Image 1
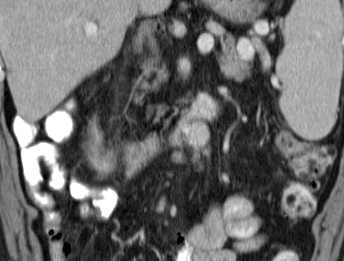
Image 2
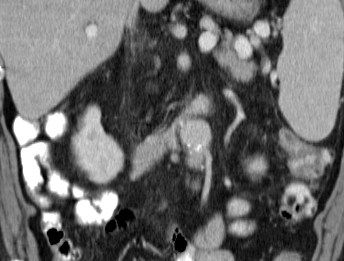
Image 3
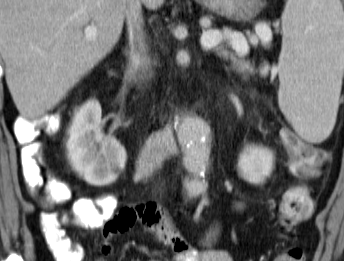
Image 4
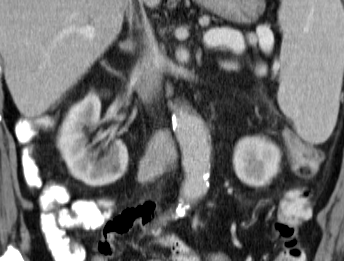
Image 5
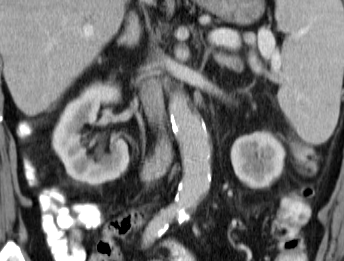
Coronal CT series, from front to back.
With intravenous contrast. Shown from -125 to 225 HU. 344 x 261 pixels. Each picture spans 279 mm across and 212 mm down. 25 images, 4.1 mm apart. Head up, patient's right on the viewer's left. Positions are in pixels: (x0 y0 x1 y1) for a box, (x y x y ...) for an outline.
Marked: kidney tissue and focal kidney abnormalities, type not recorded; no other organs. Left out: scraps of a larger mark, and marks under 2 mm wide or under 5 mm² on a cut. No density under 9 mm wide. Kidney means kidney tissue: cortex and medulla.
Right kidney: first seen on image 1. The left kidney comes into view on image 2. On image 1, right kidney (86 126 116 175). 7 by 6 mm focal abnormality of the right kidney, medial lower pole, on images 3 to 4, widest on image 3 at (112 165 123 175).
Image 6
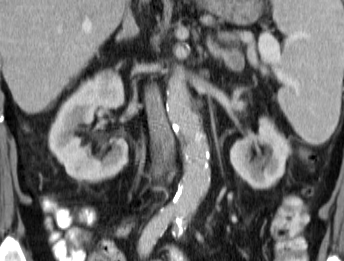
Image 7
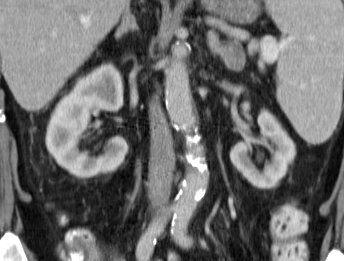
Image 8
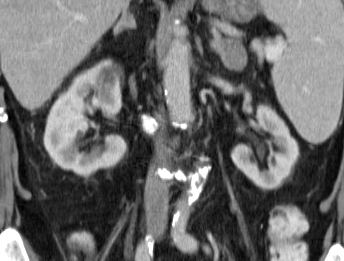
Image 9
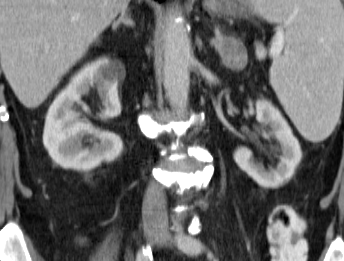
Image 9: right kidney outline (100 56 110 58 109 65 102 70 101 73 103 77 107 80 112 80 117 78 119 81 122 81 120 91 120 101 122 111 116 117 109 119 101 117 98 114 98 110 102 108 99 106 99 102 97 99 98 94 94 89 91 89 83 95 80 102 77 104 79 107 76 109 78 110 77 118 79 120 92 124 93 128 96 130 108 131 119 135 122 141 123 149 114 161 99 165 91 171 74 170 61 167 54 162 45 147 43 139 44 124 48 110 58 97 59 93 68 84 74 75 83 66) and left kidney (232 97 304 192). A focal abnormality on the right continues beyond image 9.
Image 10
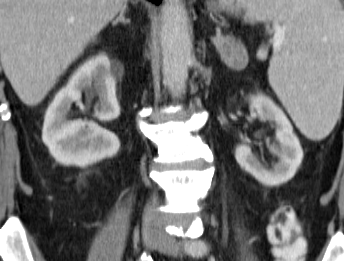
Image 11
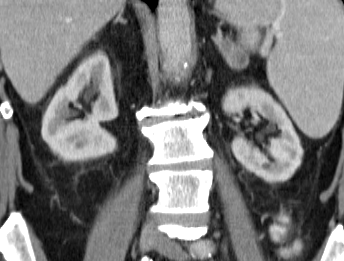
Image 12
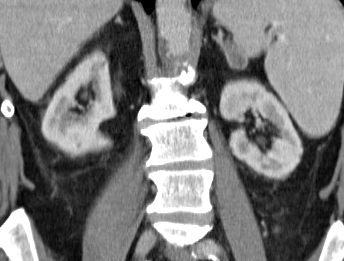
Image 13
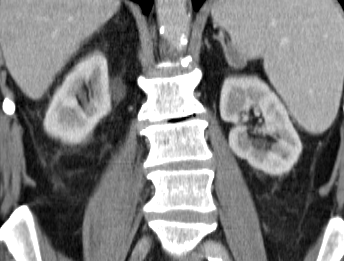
Image 10: right kidney outline (96 54 104 54 113 60 113 63 111 64 109 73 117 78 119 81 117 97 121 111 117 117 112 118 110 120 97 120 96 121 104 129 111 131 117 135 120 146 114 155 105 158 93 165 87 167 64 166 55 159 43 141 42 125 44 118 48 107 57 95 56 93 84 61 90 56) and left kidney (233 92 305 189). The right kidney has a focal abnormality of 19 by 18 mm, anteromedial upper pole, seen from image 8 to 11; on image 9 it is at (100 58 126 82); average density 15 HU, near water density. The left kidney has a focal abnormality of 6 by 4 mm, posterior lower pole, seen on image 11, (262 162 271 170). The left kidney has a focal abnormality of 5 by 4 mm, posterolateral part, at the junction of the lower pole and mid portion, on image 13 at (282 154 287 160). Another focal abnormality on the right continues beyond image 13.
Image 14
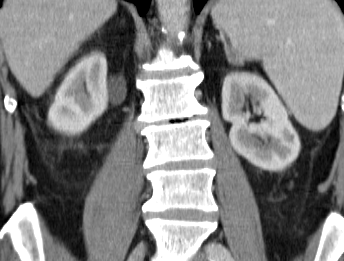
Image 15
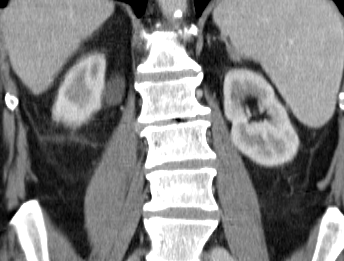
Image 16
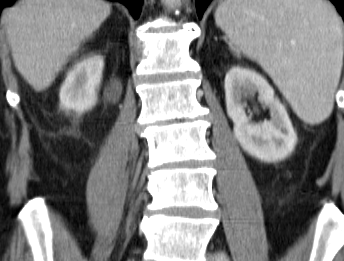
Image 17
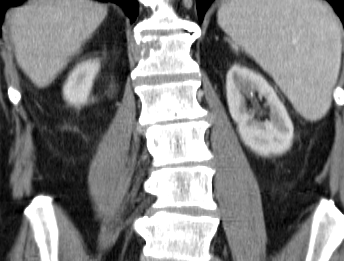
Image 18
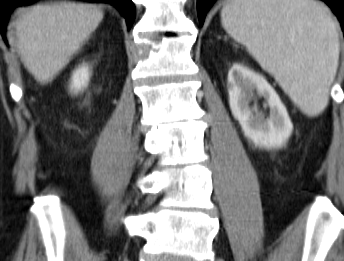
On image 17, right kidney (63 54 104 106) and left kidney (224 61 296 158). Focal abnormality of the left kidney, on image 14 at (290 133 295 139); under 5 mm on this cut. The left kidney has a focal abnormality of 5 by 5 mm, posterolateral mid portion, seen on image 16, (281 127 289 135). Focal abnormality of the right kidney, posteromedial upper pole, 26 by 16 mm, seen from image 12 to 17; on image 14 it is at (106 73 127 107); attenuation near 10 HU, near water density. The left kidney has a focal abnormality of 6 by 4 mm, medial upper pole, seen on image 18, (226 81 233 89). Focal abnormality of the left kidney, medial upper pole, 6 by 4 mm, seen from image 17 to 18; on image 18 it is at (232 70 238 77). Right kidney: last seen on image 18.
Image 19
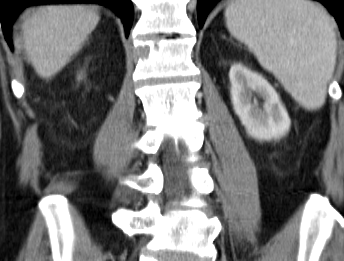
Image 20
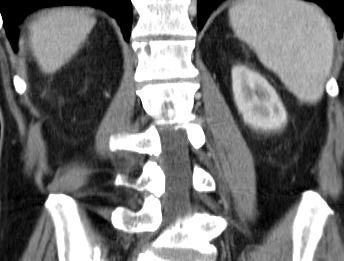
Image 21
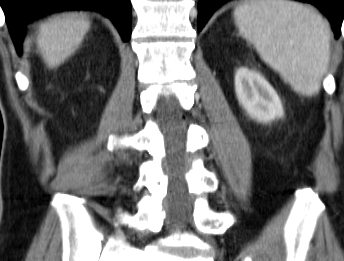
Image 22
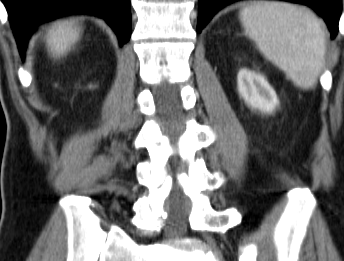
Image 22: left kidney (235 65 281 117).
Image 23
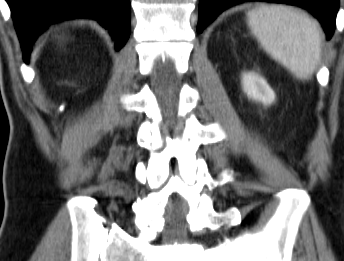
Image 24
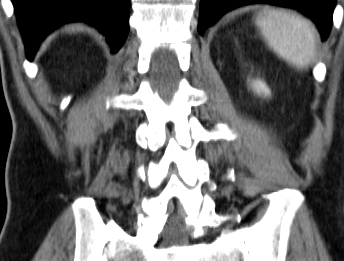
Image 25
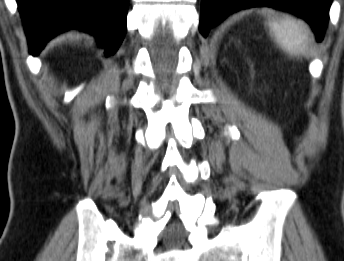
Images 23 to 25: no focal abnormality recorded. The left kidney ends on image 24.
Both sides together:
Right kidney: about 12 cm long, about 170 mL of kidney tissue, three marked focal abnormalities.
The left kidney measures about 12.5 cm from pole to pole (tissue volume about 170 mL), with six marked focal abnormalities.